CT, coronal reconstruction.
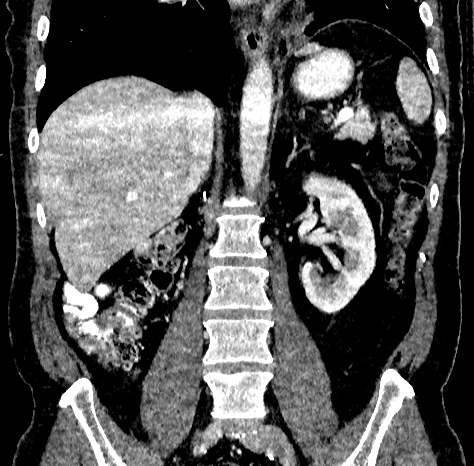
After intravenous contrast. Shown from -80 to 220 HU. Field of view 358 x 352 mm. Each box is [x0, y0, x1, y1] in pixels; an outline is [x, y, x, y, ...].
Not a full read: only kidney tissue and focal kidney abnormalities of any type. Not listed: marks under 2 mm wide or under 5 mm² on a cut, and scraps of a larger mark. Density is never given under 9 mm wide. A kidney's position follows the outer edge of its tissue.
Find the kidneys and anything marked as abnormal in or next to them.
The right kidney is not seen on this cut. Left kidney tissue: [300, 172, 378, 316].
No lesion is recorded in the left kidney on this cut.